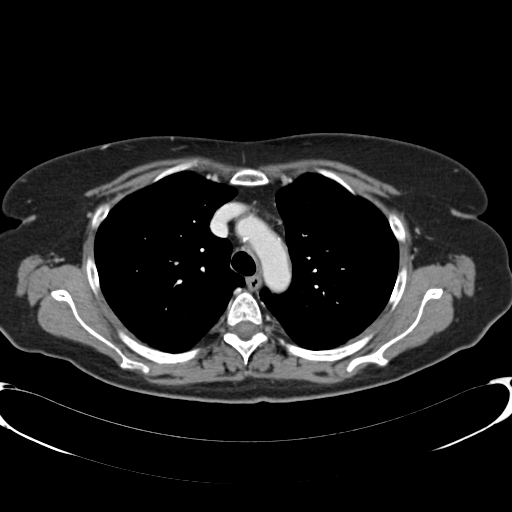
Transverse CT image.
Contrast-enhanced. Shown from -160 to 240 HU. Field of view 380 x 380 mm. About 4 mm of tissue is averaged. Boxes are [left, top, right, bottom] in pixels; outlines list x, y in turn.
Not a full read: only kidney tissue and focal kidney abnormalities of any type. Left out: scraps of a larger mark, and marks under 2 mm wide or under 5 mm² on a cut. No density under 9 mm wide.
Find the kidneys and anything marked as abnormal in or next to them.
No kidney is on this slice, which lies about 20 cm above the level of the kidney.